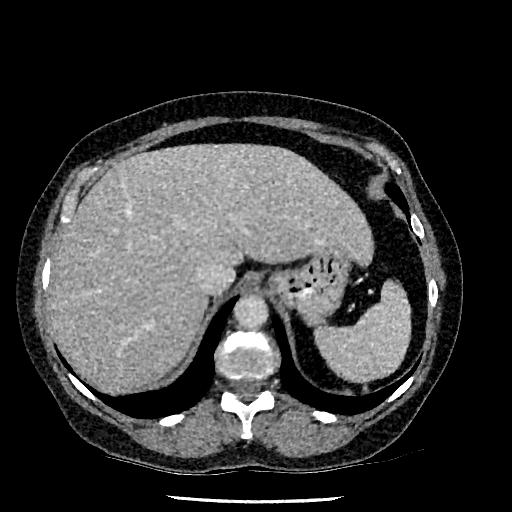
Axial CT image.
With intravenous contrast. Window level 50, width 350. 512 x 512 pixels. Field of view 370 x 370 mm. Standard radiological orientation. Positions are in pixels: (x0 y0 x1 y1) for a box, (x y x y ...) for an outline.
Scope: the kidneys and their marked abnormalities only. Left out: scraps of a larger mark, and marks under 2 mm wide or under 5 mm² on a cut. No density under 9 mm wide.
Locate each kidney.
The slice lies above the level of the kidneys, by less than 3 cm; no kidney tissue is cut.
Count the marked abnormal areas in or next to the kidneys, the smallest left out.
None.